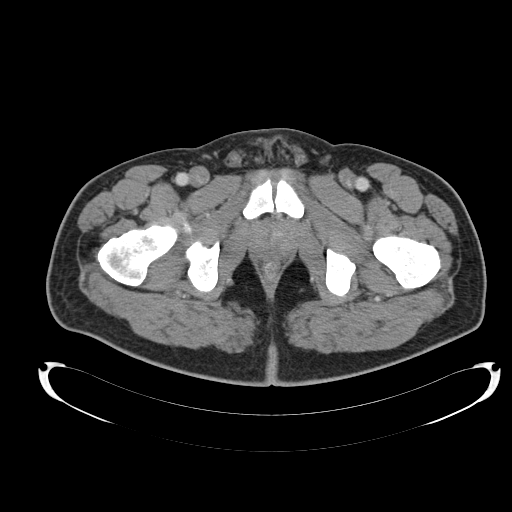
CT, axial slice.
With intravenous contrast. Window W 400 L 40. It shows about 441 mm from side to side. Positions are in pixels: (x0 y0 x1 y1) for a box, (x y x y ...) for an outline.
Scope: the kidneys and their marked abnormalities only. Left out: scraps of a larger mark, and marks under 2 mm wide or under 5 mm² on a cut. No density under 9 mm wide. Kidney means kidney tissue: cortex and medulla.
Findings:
No kidney is on this slice, which lies roughly 19 cm below the level of the kidneys.